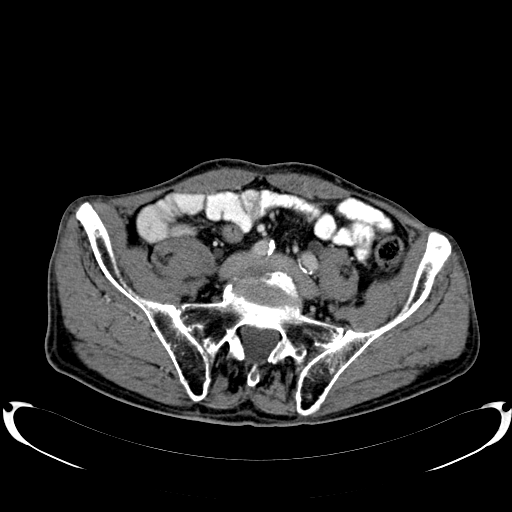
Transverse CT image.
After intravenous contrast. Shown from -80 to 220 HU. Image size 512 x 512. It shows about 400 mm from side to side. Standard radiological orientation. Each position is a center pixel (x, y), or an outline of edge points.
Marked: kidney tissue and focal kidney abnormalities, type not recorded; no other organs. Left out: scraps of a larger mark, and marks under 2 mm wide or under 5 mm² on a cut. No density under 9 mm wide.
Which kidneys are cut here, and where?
The slice lies below the level of the kidneys, by about 6 cm; no kidney tissue is cut.
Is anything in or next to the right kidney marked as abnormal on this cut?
No.
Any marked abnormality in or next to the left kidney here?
No.